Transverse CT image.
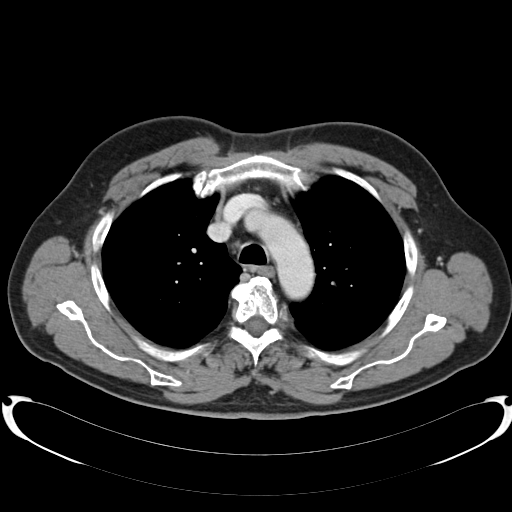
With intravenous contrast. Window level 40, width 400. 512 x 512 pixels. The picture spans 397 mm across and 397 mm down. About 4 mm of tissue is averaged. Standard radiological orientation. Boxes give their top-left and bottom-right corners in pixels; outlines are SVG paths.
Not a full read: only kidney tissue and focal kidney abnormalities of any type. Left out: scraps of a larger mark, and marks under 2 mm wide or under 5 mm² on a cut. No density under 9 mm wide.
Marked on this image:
The slice lies above the level of the kidneys, by about 21 cm; no kidney tissue is cut.